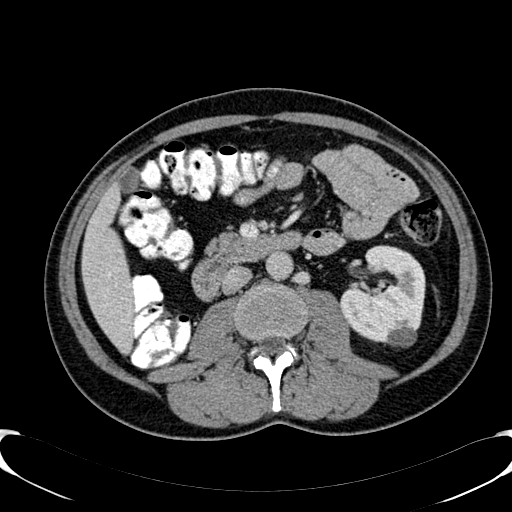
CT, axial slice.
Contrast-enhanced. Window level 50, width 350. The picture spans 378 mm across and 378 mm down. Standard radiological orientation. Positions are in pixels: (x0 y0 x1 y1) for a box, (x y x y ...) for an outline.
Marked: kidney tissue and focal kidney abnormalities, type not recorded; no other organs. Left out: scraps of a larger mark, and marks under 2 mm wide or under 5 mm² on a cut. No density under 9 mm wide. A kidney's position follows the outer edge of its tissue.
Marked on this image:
There is no right kidney. Left kidney tissue: outline (374 246 390 246 399 248 407 252 419 262 425 277 423 313 421 315 419 327 417 330 408 327 401 327 392 330 389 333 386 342 376 342 359 334 350 326 342 311 341 306 341 298 348 289 357 288 372 297 377 297 381 295 396 281 394 276 388 270 373 270 371 266 367 263 365 252 370 247), at the level of its middle third.
- The left kidney has an abnormality of 24 x 16 mm, posterior part, at (385 326 419 349); average density 25 HU, lower than the kidney tissue beside it (about 140 HU).